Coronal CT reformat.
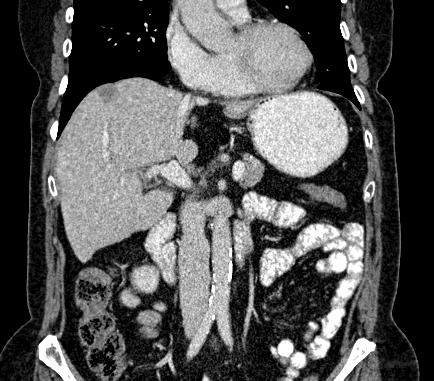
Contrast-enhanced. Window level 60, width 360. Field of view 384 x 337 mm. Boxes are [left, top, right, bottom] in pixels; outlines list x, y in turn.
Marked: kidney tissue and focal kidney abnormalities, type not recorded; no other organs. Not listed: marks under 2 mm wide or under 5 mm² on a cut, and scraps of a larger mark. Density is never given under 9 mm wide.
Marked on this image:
Right kidney tissue: [129, 263, 161, 296]. No left kidney on this image.
No focal abnormality is marked in the right kidney on this image.